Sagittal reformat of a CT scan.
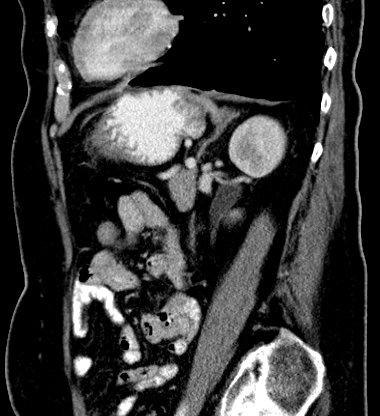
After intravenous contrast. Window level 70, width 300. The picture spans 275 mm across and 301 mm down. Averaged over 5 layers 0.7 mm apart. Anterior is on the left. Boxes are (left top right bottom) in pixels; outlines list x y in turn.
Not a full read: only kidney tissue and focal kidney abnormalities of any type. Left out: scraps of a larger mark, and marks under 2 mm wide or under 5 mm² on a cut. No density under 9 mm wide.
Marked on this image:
The left renal parenchyma is at (227 113 288 177).
No focal abnormality is marked in the left kidney on this image.